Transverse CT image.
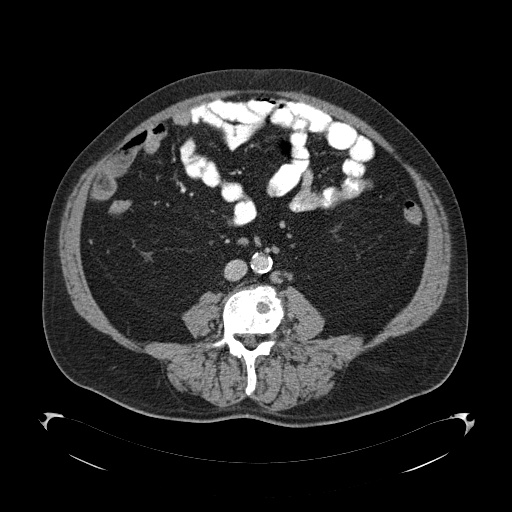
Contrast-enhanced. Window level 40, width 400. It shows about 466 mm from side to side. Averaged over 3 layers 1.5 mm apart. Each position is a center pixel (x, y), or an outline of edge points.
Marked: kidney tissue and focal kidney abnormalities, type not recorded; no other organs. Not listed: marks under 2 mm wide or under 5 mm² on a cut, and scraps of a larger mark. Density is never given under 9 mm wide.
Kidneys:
The slice lies below the level of the kidneys, by less than 3 cm; no kidney tissue is cut.